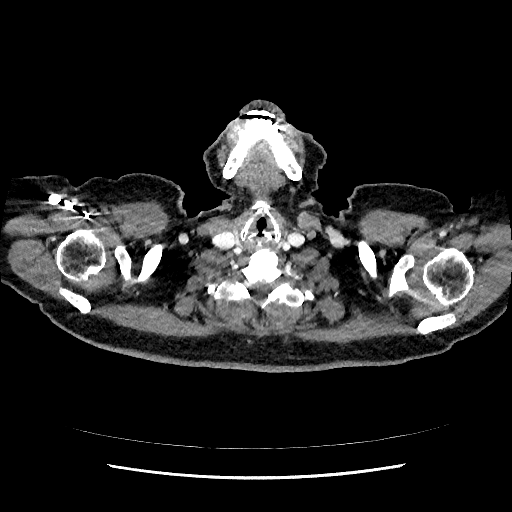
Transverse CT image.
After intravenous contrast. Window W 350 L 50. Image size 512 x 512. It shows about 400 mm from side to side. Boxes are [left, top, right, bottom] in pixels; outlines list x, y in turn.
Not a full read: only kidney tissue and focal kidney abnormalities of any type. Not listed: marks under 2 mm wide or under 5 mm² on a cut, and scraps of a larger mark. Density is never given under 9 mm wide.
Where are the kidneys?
The slice lies above the level of the kidneys, by about 22 cm; no kidney tissue is cut.
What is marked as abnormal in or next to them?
None.